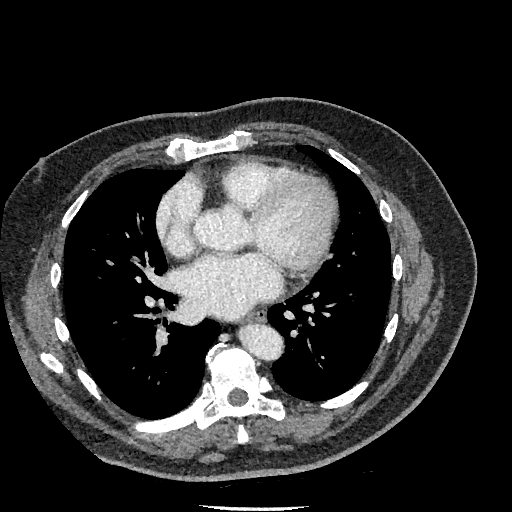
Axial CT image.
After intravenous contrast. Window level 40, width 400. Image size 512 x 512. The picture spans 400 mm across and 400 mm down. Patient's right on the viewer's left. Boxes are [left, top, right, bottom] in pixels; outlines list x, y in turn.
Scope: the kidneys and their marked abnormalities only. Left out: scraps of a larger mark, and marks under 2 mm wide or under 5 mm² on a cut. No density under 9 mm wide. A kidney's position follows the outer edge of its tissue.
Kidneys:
No kidney is on this slice, which lies about 9 cm above the level of the kidney.